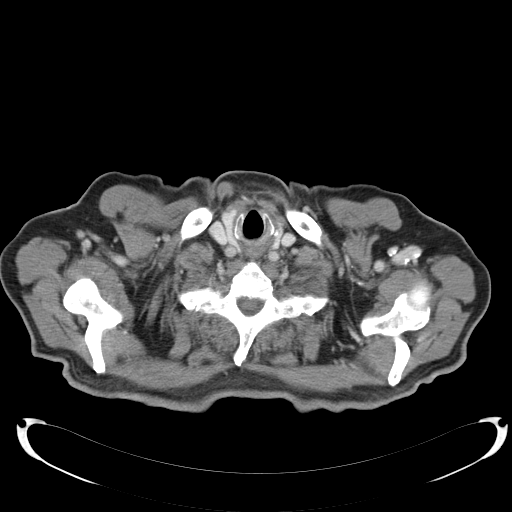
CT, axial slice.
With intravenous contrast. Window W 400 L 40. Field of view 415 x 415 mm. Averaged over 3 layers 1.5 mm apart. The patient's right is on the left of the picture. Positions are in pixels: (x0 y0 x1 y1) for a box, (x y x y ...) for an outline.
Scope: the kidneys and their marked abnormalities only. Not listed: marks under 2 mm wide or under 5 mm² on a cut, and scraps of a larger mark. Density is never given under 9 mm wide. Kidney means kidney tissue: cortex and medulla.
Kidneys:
No kidney is on this slice, which lies roughly 30 cm above the level of the kidneys.